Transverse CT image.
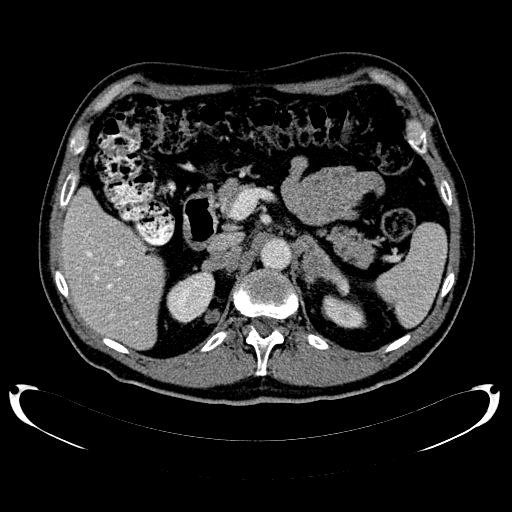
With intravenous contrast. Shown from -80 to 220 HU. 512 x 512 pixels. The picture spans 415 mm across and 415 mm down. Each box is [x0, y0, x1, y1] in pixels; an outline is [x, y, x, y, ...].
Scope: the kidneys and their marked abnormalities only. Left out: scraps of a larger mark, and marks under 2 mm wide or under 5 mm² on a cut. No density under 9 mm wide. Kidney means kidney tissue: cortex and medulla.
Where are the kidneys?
The right renal parenchyma is at [167, 272, 216, 323], cut through its upper pole. Left kidney tissue: [320, 294, 366, 329]; the slice crosses its upper pole.
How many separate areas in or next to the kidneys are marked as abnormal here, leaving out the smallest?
None.
No focal abnormality is marked in either kidney on this image.